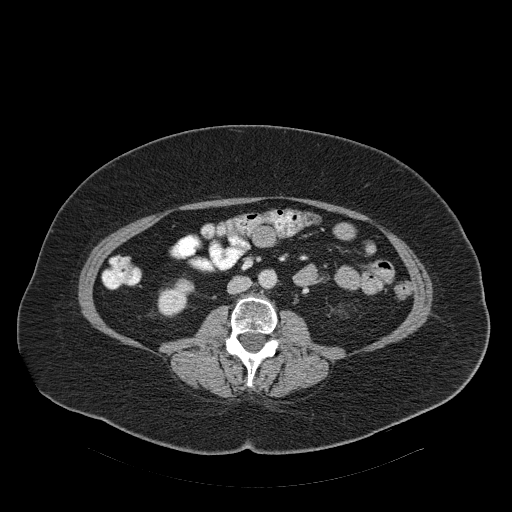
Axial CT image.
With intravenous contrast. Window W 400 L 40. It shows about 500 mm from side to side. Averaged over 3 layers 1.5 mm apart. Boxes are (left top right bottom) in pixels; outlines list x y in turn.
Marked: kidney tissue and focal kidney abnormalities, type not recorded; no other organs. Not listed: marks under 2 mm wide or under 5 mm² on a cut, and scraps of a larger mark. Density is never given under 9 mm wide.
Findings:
Right kidney (158 279 195 316), cut through its lower pole. The left kidney ends at about this level.
No focal abnormality is marked in the right kidney on this image.